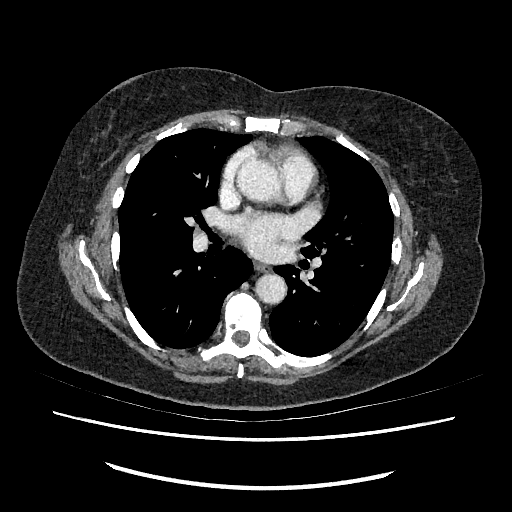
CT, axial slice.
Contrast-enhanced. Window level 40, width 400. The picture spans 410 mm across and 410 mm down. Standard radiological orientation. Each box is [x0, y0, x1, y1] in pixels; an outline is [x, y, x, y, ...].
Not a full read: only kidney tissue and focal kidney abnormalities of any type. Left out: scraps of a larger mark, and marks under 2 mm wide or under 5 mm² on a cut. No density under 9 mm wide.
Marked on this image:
No kidney is on this slice, which lies about 12 cm above the level of the kidneys.